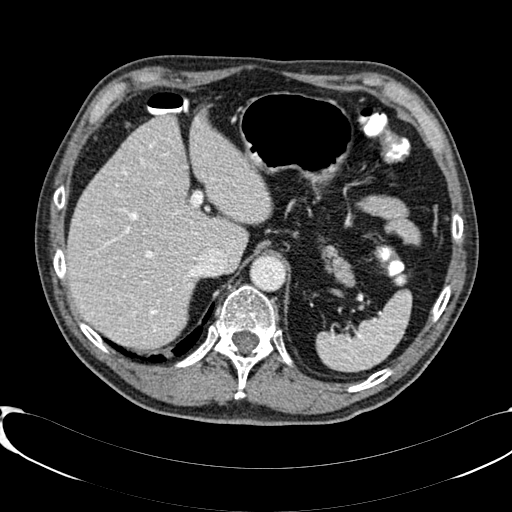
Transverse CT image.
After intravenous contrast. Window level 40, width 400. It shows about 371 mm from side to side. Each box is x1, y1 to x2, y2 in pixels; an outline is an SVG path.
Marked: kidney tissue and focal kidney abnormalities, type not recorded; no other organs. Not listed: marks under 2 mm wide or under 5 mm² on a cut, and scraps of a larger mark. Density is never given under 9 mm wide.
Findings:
The slice lies above the level of the kidneys, by roughly 3 cm; no kidney tissue is cut.